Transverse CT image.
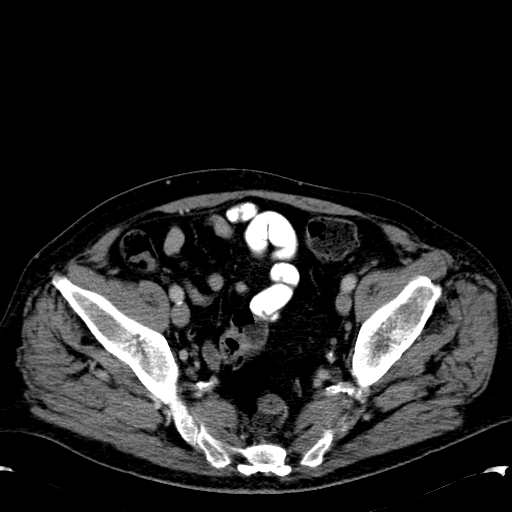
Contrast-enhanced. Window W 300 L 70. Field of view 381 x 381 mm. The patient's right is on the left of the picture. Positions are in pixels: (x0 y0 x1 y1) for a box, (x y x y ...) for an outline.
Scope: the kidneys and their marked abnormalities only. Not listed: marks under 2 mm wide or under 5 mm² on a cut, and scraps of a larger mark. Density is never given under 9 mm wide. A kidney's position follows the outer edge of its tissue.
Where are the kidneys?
The slice lies below the level of the kidneys, by roughly 13 cm; no kidney tissue is cut.
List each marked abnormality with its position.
None.